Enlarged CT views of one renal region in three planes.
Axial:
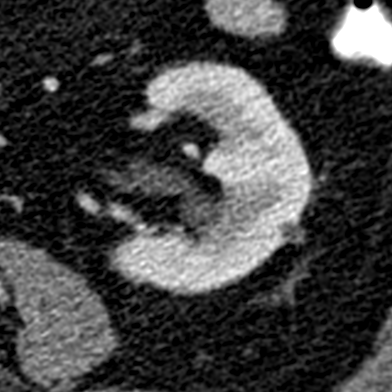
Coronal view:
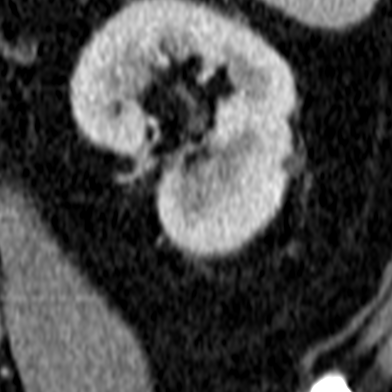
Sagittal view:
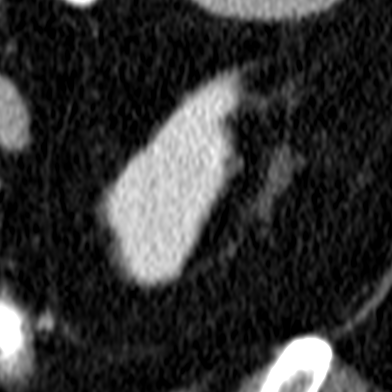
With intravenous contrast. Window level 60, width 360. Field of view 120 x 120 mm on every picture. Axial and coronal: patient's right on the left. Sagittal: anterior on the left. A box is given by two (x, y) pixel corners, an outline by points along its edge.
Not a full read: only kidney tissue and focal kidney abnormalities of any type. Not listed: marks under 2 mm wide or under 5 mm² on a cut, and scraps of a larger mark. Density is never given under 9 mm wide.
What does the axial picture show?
Left kidney tissue: outline (187, 63) (219, 63) (225, 66) (234, 66) (237, 71) (250, 74) (256, 83) (261, 83) (263, 90) (269, 93) (272, 96) (272, 101) (279, 106) (284, 120) (292, 126) (297, 141) (301, 143) (304, 150) (307, 168) (311, 170) (311, 196) (306, 200) (304, 213) (298, 216) (295, 221) (283, 221) (275, 227) (284, 242) (279, 250) (273, 253) (269, 260) (257, 265) (249, 275) (244, 275) (241, 280) (237, 280) (229, 285) (222, 285) (218, 290) (207, 290) (205, 292) (174, 292) (164, 289) (162, 285) (155, 285) (152, 282) (133, 280) (130, 275) (125, 275) (112, 259) (112, 251) (115, 246) (130, 240) (132, 236) (163, 236) (167, 233) (180, 233) (185, 236) (200, 235) (203, 232) (203, 227) (220, 212) (220, 208) (225, 200) (225, 188) (220, 178) (203, 168) (206, 155) (220, 141) (220, 134) (201, 115) (160, 108) (157, 105) (148, 103) (144, 99) (144, 92) (147, 84) (151, 82) (152, 76) (164, 71) (167, 66) (182, 66); the slice crosses its middle third.
The left kidney has a focal abnormality of 11 mm, posterolateral part, at (273, 219)-(308, 247).
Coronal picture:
Left kidney tissue: (68, 0)-(299, 261).
9 mm focal abnormality of the left kidney, lateral middle third, at (276, 147)-(308, 176).
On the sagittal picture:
The left renal parenchyma is at (102, 74)-(240, 290).
Focal abnormality of the left kidney, posterior middle third, 8 mm, at (220, 148)-(245, 176).
Axial (273, 219)-(308, 247), coronal (276, 147)-(308, 176) and sagittal (220, 148)-(245, 176) show the same focal abnormality: left kidney, posterolateral middle third, transverse 10 mm, AP 7 mm, craniocaudal 8 mm.